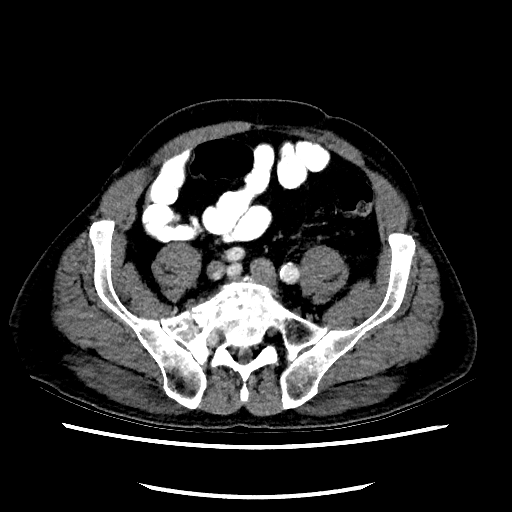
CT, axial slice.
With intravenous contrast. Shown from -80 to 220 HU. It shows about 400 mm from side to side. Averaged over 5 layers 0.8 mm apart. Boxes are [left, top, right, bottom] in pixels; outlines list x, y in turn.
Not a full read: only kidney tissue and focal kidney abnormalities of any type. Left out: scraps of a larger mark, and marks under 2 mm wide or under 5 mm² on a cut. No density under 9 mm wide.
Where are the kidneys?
The slice lies below the level of the kidneys, by roughly 8 cm; no kidney tissue is cut.
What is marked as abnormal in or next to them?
None.